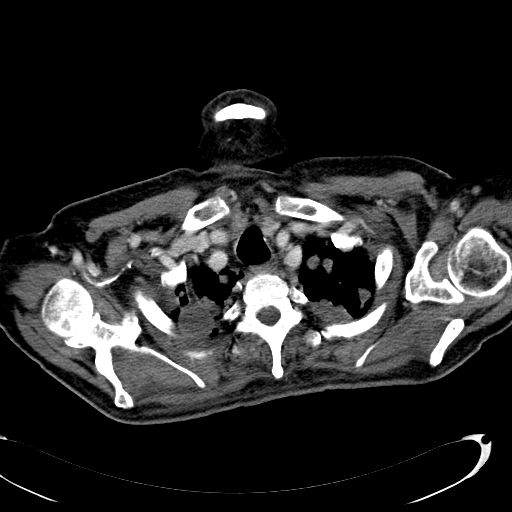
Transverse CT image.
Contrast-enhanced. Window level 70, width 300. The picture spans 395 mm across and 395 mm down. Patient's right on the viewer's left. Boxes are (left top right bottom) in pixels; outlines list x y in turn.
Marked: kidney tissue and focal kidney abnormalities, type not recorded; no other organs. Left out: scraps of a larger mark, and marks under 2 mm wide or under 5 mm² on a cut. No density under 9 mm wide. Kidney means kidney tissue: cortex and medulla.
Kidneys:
No kidney is on this slice, which lies roughly 24 cm above the level of the kidneys.